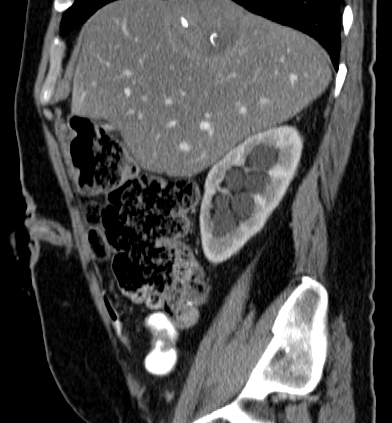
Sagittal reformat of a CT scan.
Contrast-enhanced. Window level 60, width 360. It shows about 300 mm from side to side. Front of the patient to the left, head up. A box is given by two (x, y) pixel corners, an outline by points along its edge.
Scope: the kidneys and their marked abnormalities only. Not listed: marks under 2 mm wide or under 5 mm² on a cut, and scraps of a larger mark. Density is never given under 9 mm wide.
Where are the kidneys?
Right kidney tissue: (198, 123)-(305, 266).
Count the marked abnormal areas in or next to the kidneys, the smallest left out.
None.
No focal abnormality is recorded in the right kidney on this cut.